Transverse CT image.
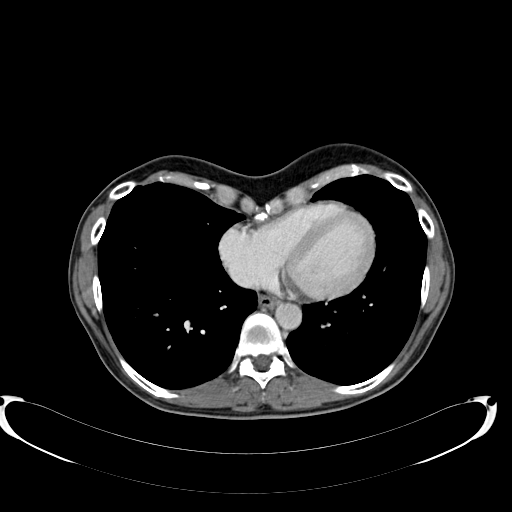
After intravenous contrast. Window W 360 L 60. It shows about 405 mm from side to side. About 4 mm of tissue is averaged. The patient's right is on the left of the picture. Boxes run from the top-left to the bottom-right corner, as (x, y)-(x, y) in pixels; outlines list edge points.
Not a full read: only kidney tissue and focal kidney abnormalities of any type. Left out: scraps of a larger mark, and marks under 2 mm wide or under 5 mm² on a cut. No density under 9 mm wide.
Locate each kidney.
No kidney is on this slice, which lies roughly 7 cm above the level of the kidney.
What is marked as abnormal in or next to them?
None.